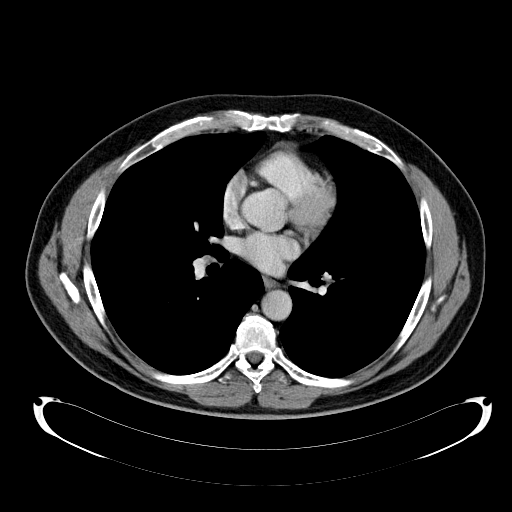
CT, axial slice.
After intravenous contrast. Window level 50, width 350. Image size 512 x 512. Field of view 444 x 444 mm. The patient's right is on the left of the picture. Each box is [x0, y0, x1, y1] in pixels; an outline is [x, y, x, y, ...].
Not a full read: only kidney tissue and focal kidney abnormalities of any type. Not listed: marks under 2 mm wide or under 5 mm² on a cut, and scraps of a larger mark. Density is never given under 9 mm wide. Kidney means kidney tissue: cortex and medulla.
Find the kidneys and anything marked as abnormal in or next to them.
The slice lies above the level of the kidneys, by about 15 cm; no kidney tissue is cut.